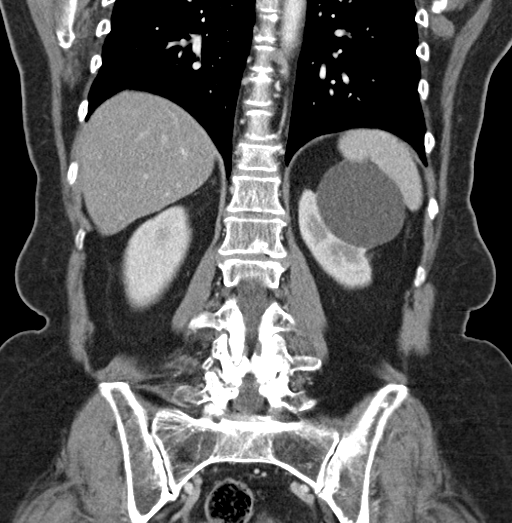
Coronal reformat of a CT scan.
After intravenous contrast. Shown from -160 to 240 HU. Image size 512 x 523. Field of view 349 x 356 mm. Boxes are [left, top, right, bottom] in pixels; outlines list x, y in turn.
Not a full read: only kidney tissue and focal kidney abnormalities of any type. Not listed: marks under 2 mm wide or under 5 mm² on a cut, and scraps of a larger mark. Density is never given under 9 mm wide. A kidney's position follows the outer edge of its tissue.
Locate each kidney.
The right renal parenchyma is at [123, 205, 191, 306]. Left kidney tissue: outline [317, 189, 318, 211, 320, 219, 324, 224, 335, 236, 345, 242, 355, 247, 368, 249, 367, 254, 372, 270, 372, 277, 370, 282, 364, 286, 350, 287, 336, 280, 318, 263, 304, 241, 299, 224, 299, 210, 302, 201, 302, 196, 306, 191, 313, 192].
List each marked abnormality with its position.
- 64 by 54 mm focal lesion of the left kidney, outline [344, 161, 354, 163, 361, 161, 370, 161, 373, 163, 396, 185, 402, 201, 404, 209, 404, 219, 397, 235, 389, 241, 371, 249, 357, 248, 337, 238, 320, 220, 317, 206, 319, 184, 326, 172, 330, 168]; about 10 HU inside, near water density.